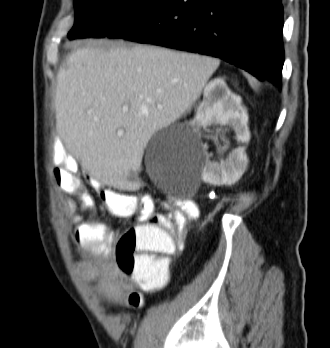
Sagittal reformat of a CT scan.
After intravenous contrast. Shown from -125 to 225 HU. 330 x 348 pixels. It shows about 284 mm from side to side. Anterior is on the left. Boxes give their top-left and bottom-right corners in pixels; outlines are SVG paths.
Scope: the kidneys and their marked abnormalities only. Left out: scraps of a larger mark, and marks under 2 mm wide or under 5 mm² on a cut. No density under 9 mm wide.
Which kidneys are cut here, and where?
Right kidney tissue: outline M216 77H228L226 83L240 94L243 103L248 108V124L250 128V139L248 143L245 145L247 164L237 165L238 167L245 166V173L243 177L234 183L225 186L209 185L201 182L203 168L206 161L205 149L212 155L210 159L214 162H218L226 158L233 148L240 146L244 144L236 143V132L224 125H210L204 131L194 130L192 125L194 115L202 100L203 93L207 84L210 80Z.
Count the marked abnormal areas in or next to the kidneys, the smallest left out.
Three.
- 74 mm abnormality of the right kidney, outline M191 118L193 127L197 131H203L198 137L206 151V163L202 174V180L195 194L189 200L185 202H170L169 198L151 182L145 170L144 152L151 139V136L155 131L169 125L172 122H182Z; average density 15 HU, near water density.
- Right renal abnormality, at x1=208 y1=83 x2=228 y2=101; only its edge is cut here.
- Right renal abnormality, at x1=235 y1=163 x2=249 y2=168; seen only at its margin on this cut.